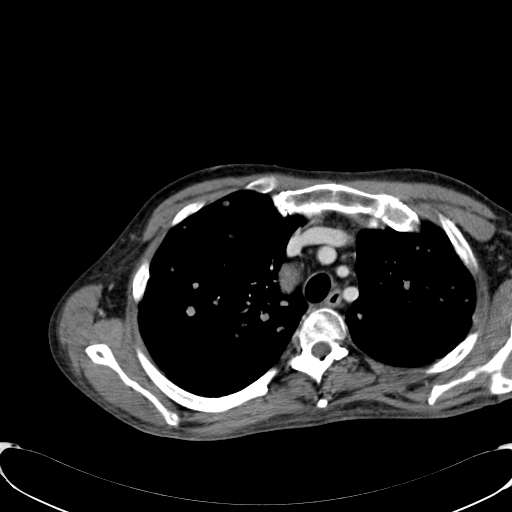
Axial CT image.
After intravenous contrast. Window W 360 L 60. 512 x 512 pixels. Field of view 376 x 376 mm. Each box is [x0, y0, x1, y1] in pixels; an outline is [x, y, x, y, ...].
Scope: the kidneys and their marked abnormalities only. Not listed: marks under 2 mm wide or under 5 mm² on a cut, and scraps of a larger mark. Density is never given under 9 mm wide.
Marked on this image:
The slice lies above the level of the kidneys, by about 20 cm; no kidney tissue is cut.